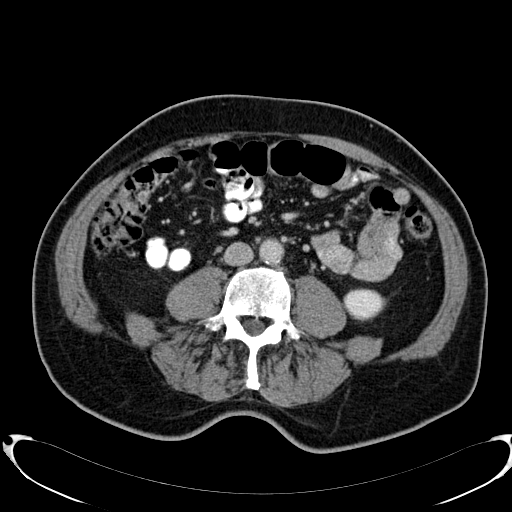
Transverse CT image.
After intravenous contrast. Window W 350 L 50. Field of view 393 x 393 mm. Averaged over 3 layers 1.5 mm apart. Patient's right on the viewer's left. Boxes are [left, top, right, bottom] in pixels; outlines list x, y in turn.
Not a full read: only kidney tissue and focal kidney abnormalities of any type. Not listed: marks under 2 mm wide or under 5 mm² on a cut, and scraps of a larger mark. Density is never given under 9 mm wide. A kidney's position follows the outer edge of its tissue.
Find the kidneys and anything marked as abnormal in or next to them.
The right kidney is not seen on this cut. The left renal parenchyma is at [343, 287, 386, 321], cut through its lower pole.
The left kidney shows no marked abnormality here.